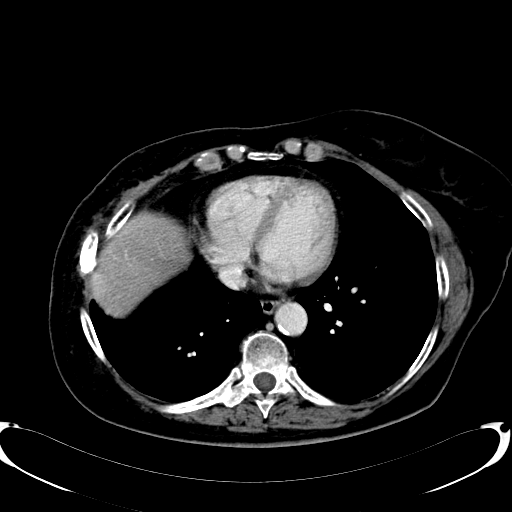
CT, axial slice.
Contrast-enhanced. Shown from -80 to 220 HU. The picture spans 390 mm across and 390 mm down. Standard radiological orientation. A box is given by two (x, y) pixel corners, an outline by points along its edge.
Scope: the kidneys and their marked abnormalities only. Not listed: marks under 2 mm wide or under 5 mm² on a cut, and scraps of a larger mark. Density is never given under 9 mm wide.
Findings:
This slice is about 9 cm above the level of the kidney and shows no kidney.